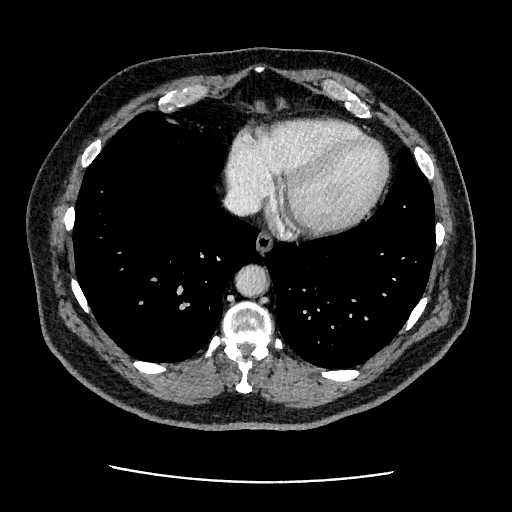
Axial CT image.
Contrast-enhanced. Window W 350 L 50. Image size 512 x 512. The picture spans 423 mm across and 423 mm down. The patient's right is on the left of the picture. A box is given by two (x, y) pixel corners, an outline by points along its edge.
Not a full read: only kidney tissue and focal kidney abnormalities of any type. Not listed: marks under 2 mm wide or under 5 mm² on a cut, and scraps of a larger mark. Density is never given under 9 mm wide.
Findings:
This slice is roughly 7 cm above the level of the kidneys and shows no kidney.